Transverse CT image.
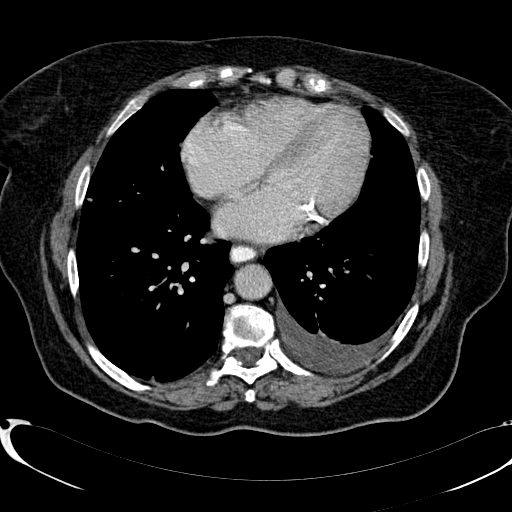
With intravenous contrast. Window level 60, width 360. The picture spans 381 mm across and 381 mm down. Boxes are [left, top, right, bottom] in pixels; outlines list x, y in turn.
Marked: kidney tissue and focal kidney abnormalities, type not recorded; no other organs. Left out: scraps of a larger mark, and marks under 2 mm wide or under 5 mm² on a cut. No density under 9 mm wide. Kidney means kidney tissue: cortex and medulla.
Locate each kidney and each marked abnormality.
This slice is roughly 8 cm above the level of the kidneys and shows no kidney.